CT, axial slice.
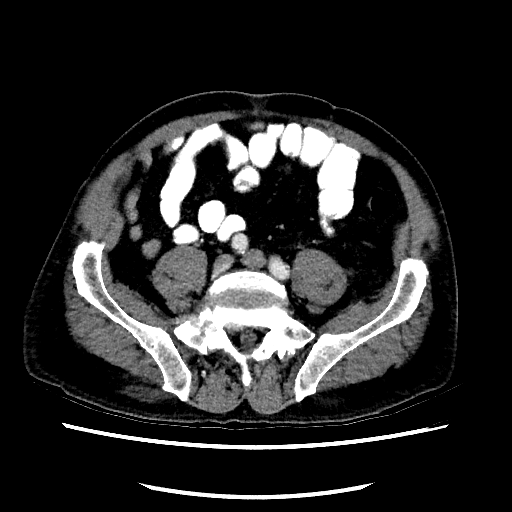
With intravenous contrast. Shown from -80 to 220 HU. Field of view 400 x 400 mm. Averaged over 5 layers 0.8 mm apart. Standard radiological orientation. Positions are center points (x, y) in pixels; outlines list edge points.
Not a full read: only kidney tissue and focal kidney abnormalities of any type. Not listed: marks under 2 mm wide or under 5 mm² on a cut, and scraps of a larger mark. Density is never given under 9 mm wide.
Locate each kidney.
The slice lies below the level of the kidneys, by roughly 6 cm; no kidney tissue is cut.
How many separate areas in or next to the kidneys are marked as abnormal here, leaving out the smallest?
None.